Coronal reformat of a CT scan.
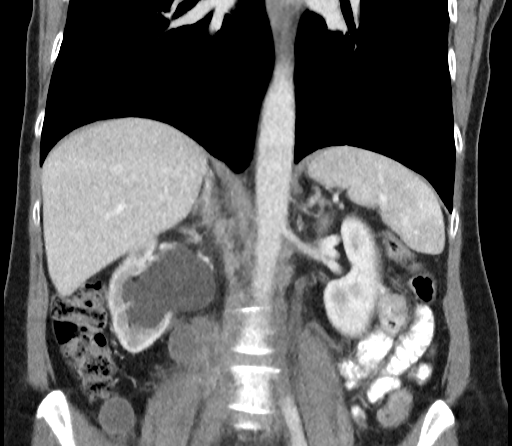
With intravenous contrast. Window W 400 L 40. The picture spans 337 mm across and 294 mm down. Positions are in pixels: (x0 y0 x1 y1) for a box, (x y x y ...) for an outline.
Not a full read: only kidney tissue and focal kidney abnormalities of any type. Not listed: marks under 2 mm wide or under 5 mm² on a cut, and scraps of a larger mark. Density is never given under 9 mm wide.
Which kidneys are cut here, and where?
The right renal parenchyma is at (106 237 174 356). Left kidney (322 217 383 338).
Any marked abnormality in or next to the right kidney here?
No. No focal abnormality is marked in the right kidney on this image.
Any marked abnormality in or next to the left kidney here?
No. No lesion is recorded in the left kidney on this cut.